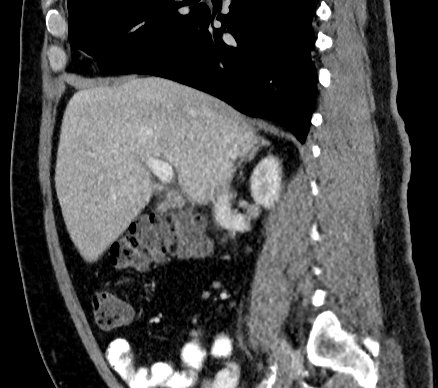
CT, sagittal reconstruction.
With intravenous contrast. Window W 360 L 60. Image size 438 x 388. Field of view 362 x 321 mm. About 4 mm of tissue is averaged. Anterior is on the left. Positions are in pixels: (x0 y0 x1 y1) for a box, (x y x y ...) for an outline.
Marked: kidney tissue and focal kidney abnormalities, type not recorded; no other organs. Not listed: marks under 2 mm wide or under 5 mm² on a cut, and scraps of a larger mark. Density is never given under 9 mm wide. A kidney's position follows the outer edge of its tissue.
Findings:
Right kidney (249 154 284 207).
The right kidney shows no marked lesion here.